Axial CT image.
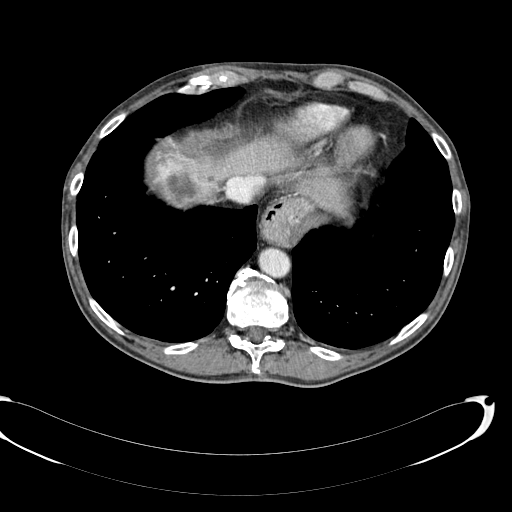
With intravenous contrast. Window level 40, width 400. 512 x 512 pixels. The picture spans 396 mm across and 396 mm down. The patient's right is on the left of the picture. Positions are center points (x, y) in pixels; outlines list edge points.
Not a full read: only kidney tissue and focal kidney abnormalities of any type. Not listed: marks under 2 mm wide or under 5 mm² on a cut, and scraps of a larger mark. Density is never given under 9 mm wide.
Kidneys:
The slice lies above the level of the kidney, by roughly 4 cm; no kidney tissue is cut.